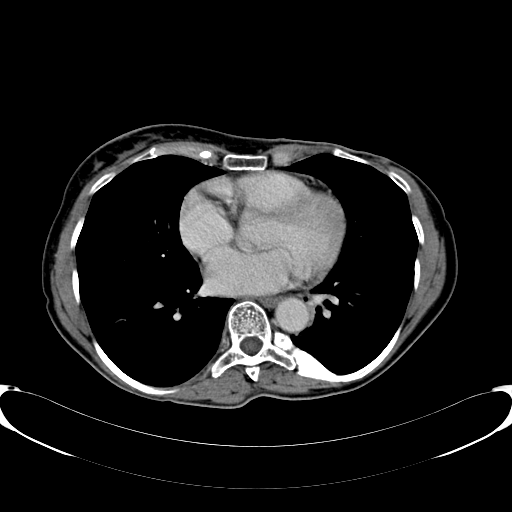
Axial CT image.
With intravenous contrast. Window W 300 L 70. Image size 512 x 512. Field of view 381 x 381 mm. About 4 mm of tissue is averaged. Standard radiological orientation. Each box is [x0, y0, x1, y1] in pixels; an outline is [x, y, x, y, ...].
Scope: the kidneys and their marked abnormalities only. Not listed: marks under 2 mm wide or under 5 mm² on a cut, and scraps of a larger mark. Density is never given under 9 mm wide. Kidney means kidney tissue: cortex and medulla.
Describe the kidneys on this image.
This slice is roughly 9 cm above the level of the kidneys and shows no kidney.